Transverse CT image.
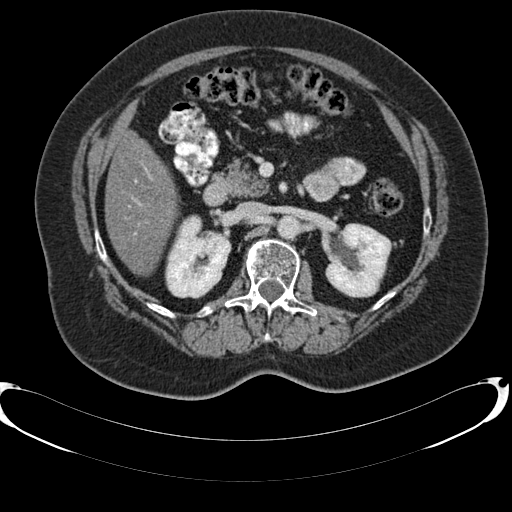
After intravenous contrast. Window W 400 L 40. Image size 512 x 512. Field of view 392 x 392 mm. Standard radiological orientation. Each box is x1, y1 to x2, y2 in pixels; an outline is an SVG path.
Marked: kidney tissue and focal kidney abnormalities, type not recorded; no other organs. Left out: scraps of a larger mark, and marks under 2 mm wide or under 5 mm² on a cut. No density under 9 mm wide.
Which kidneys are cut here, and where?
Right kidney tissue: outline M191 217H199L201 219V229L196 236L198 238H205L206 236L212 234H221L230 242L231 252L227 258L225 268L222 270L220 282L218 280L215 283L201 297L180 298L170 293L172 291L168 287V257L170 256L176 239L178 238L180 227L188 218Z. Left kidney tissue: outline M349 224H361L368 226L370 229L384 235L391 242L386 272L381 283L373 293L374 295L372 296L356 297L350 296L347 293H343L332 285L328 281L326 276L327 267L335 260L344 264L352 273H357L363 268V266L358 256L359 249L349 244L344 238L345 226Z; the slice crosses its interpolar region.
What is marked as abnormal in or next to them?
No focal abnormality is marked in either kidney on this image.